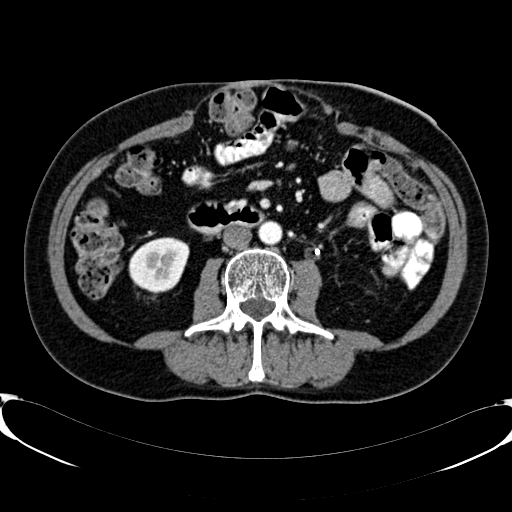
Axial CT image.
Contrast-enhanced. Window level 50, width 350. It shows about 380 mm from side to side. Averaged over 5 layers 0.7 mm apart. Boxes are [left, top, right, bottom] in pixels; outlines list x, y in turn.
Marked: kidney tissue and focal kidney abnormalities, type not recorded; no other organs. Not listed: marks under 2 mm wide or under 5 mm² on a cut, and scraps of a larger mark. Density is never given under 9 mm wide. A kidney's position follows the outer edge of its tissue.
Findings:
The right renal parenchyma is at [127, 236, 191, 294]; the slice crosses its lower third. This cut lies at the very end of the left kidney.
No focal abnormality is marked in the right kidney on this image.